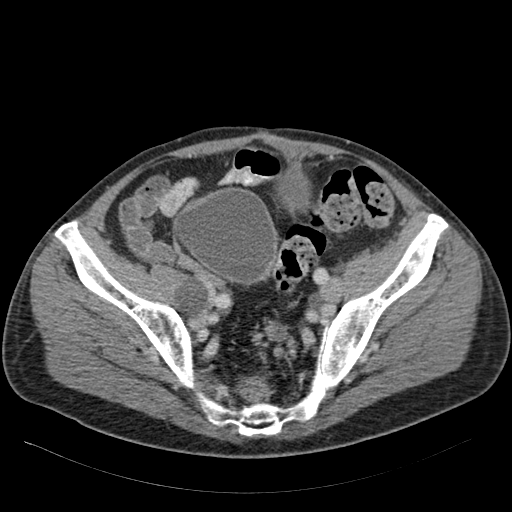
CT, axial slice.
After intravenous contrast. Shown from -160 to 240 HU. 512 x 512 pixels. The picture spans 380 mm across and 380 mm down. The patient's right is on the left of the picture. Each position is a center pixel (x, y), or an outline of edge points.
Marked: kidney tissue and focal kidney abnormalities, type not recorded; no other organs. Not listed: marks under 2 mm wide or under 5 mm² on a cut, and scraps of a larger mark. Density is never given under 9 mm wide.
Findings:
This slice is about 9 cm below the level of the kidneys and shows no kidney.